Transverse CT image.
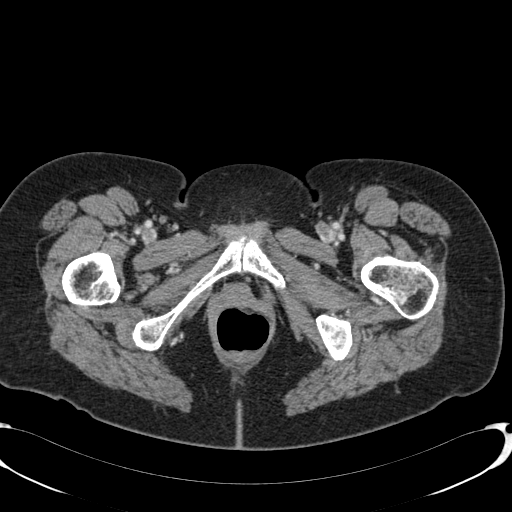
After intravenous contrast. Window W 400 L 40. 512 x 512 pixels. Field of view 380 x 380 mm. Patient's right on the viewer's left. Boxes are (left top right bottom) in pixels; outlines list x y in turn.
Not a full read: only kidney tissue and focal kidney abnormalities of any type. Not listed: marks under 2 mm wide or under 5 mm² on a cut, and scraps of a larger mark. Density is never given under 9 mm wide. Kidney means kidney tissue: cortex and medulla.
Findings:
No kidney is on this slice, which lies roughly 20 cm below the level of the kidneys.